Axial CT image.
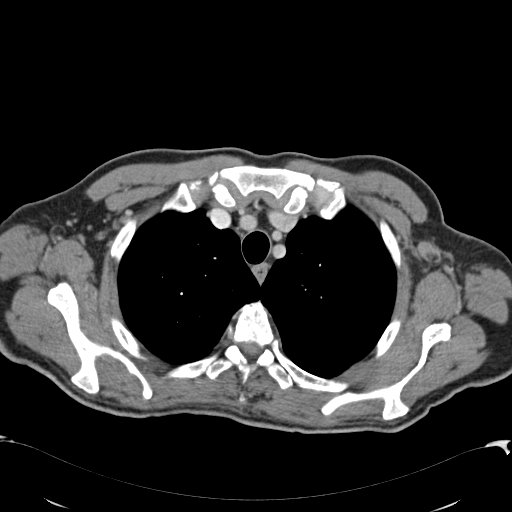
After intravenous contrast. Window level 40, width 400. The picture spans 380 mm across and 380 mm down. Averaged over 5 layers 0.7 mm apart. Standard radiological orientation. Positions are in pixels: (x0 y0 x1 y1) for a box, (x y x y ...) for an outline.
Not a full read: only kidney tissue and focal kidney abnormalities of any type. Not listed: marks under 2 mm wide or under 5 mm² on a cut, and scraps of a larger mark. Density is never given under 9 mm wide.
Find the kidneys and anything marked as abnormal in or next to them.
No kidney is on this slice, which lies about 21 cm above the level of the kidneys.